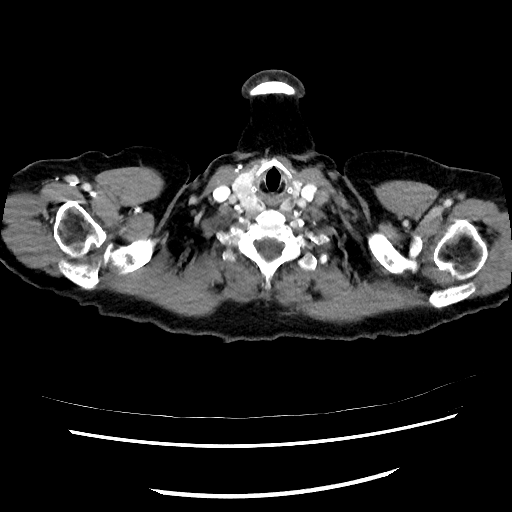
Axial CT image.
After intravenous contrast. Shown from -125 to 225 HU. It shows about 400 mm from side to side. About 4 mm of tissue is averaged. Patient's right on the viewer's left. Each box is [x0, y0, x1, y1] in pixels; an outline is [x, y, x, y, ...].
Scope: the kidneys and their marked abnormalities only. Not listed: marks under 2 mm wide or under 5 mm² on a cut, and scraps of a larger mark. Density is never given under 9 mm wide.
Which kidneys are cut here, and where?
This slice is about 25 cm above the level of the kidneys and shows no kidney.
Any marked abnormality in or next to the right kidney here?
No.
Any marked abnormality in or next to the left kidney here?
No.